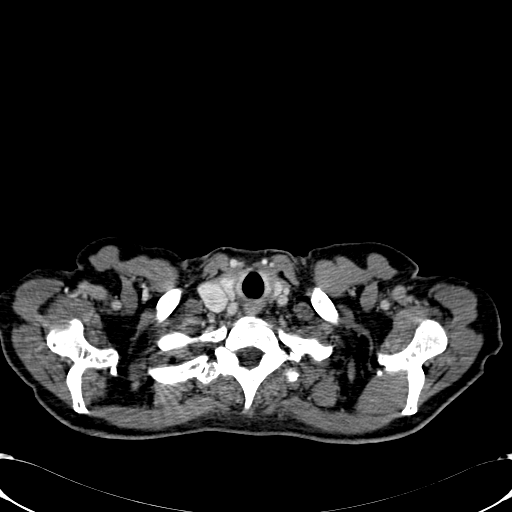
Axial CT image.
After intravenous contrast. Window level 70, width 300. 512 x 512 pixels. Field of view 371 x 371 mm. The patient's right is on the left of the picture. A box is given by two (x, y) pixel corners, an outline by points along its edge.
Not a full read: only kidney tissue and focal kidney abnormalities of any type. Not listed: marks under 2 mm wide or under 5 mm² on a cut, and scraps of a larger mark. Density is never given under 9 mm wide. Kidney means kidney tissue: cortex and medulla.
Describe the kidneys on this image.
This slice is about 29 cm above the level of the kidneys and shows no kidney.